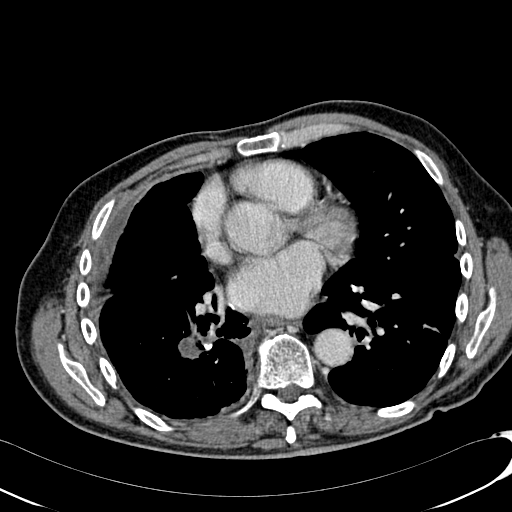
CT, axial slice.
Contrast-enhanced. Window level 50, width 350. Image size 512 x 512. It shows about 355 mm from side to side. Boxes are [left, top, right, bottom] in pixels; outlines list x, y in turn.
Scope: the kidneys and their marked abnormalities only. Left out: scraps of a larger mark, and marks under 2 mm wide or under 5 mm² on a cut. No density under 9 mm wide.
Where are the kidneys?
This slice is roughly 10 cm above the level of the kidneys and shows no kidney.
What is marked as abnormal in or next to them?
None.